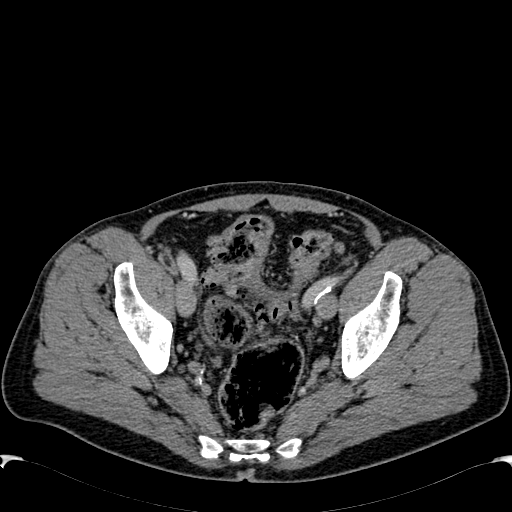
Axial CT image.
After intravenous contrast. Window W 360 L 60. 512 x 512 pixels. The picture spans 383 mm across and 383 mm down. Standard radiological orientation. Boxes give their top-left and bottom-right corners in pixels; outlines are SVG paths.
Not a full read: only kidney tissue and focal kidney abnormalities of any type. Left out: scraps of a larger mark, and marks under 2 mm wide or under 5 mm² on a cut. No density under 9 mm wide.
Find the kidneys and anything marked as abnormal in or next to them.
This slice is about 13 cm below the level of the kidneys and shows no kidney.